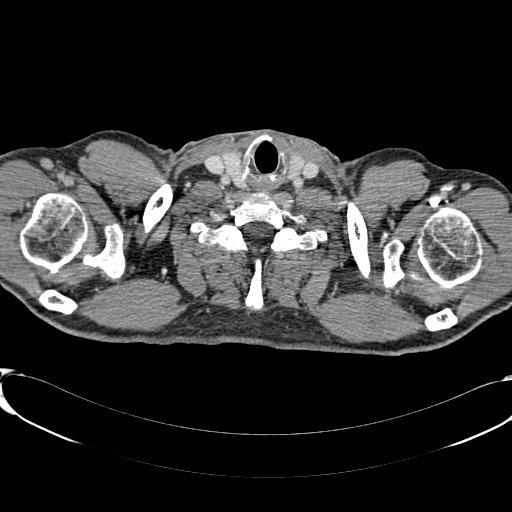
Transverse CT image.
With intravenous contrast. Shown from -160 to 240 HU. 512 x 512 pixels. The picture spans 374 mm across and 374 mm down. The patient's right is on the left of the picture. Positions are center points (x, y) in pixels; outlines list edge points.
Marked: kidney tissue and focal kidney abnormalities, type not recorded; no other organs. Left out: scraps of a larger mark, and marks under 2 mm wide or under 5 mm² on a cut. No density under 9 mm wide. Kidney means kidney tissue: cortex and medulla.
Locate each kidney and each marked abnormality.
No kidney is on this slice, which lies about 28 cm above the level of the kidneys.